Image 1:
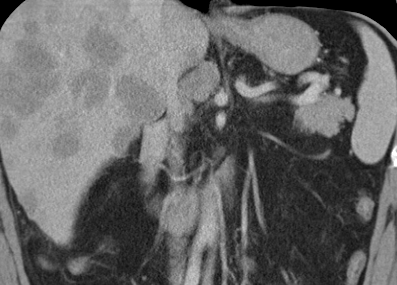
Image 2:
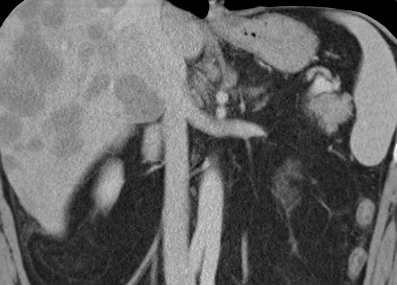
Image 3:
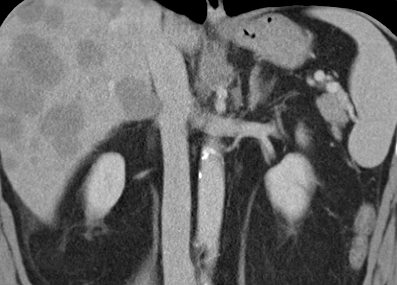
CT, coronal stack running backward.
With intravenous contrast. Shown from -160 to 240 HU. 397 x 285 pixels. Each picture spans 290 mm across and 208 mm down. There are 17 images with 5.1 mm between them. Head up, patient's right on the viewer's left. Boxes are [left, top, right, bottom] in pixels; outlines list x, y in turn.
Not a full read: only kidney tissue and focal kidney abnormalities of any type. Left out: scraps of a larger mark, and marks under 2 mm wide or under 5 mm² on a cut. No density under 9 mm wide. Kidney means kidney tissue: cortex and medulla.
Right kidney: first seen on image 2. Left kidney: first seen on image 3. Image 3: right kidney [84, 151, 127, 220]. No focal abnormality is marked on images 1 to 3.
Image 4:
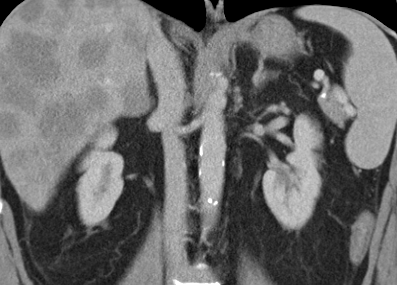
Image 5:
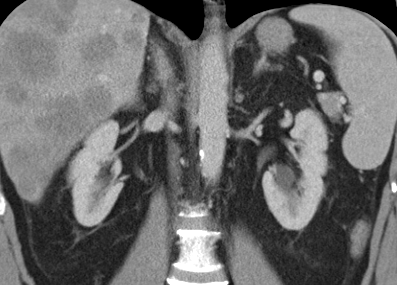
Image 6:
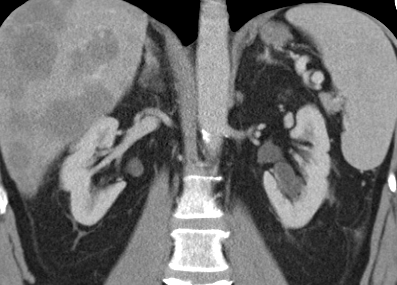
Image 5: right kidney [67, 119, 125, 229] and left kidney outline [304, 110, 320, 118, 323, 123, 328, 138, 328, 147, 325, 153, 328, 164, 323, 176, 324, 191, 317, 208, 307, 226, 303, 230, 294, 231, 285, 229, 270, 210, 263, 190, 263, 176, 267, 171, 275, 172, 277, 183, 281, 186, 282, 189, 296, 192, 298, 194, 299, 194, 302, 191, 300, 186, 301, 172, 297, 160, 301, 148, 300, 145, 291, 136, 291, 132, 295, 126, 297, 114]. Marked area at the sinus of the left kidney, on images 5 to 6, widest on image 5 at [276, 165, 295, 183]; as with every area marked in the sinus, lesion and collecting system are not told apart; about 5 HU inside, close to water in density. Another marked area on the left continues beyond image 6.
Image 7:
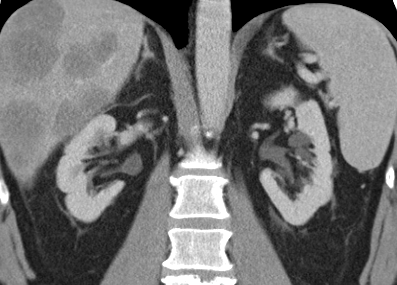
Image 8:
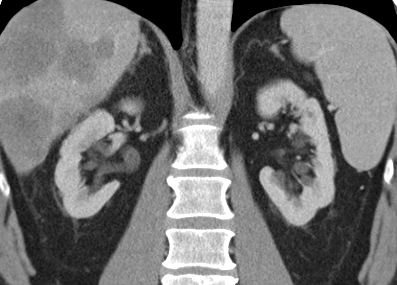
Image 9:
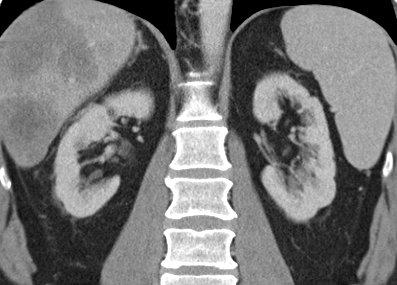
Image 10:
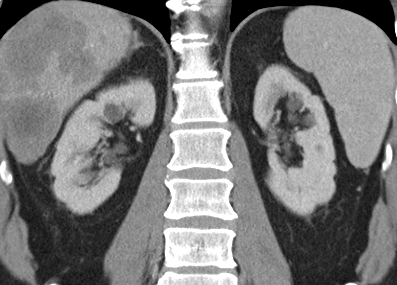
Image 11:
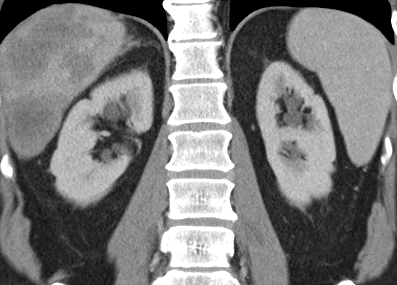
Image 7: right kidney [55, 112, 126, 224] and left kidney outline [288, 88, 296, 92, 297, 97, 301, 102, 313, 100, 319, 106, 325, 121, 326, 129, 328, 131, 330, 141, 330, 154, 333, 162, 332, 193, 326, 204, 319, 208, 311, 219, 303, 226, 292, 226, 284, 220, 277, 210, 277, 208, 270, 200, 260, 180, 261, 173, 265, 169, 270, 169, 277, 175, 277, 181, 280, 187, 292, 200, 295, 200, 302, 192, 304, 186, 310, 181, 310, 175, 313, 165, 312, 160, 314, 157, 312, 150, 314, 146, 309, 138, 299, 132, 296, 118, 296, 110, 291, 106, 286, 108, 271, 108, 267, 104, 268, 99, 272, 95]. Area marked in the left renal sinus, seen from image 6 to 7; on image 7 it is at [297, 150, 311, 158]. Marked area at the sinus of the left kidney, on image 8 at [293, 161, 309, 177]. Marked area at the sinus of the left kidney, on images 6 to 8, widest on image 7 at [289, 134, 307, 144]. Focal abnormality of the right kidney, anteromedial part, at the junction of the interpolar region and upper pole, 17 x 15 mm, seen from image 9 to 11; on image 10 it is at [102, 102, 128, 124]; mean about 15 HU, darker than the nearby kidney tissue (about 105 HU).
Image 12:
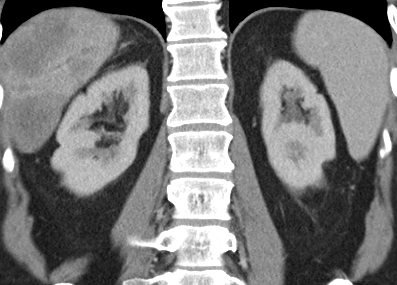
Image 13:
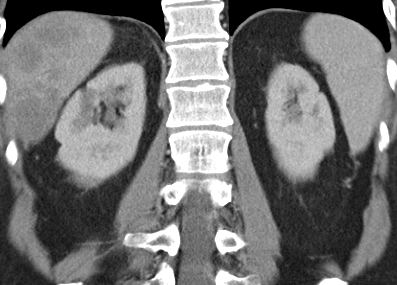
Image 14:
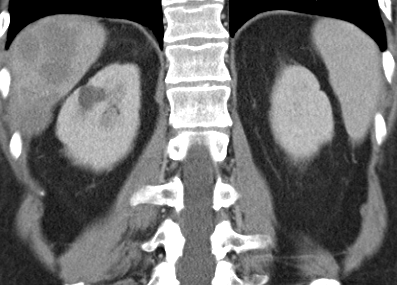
Image 14: right kidney outline [115, 62, 133, 64, 139, 70, 141, 93, 139, 127, 128, 154, 119, 162, 116, 163, 111, 169, 103, 172, 95, 172, 91, 169, 85, 168, 75, 163, 72, 158, 68, 155, 66, 152, 65, 145, 57, 134, 58, 119, 59, 114, 66, 100, 77, 89, 80, 89, 78, 98, 80, 110, 83, 113, 85, 113, 90, 110, 95, 103, 103, 101, 107, 96, 105, 91, 102, 88, 95, 88, 89, 86, 88, 83, 99, 71, 109, 64] and left kidney [268, 63, 336, 164]. The right kidney shows a marked area that goes on past image 14.
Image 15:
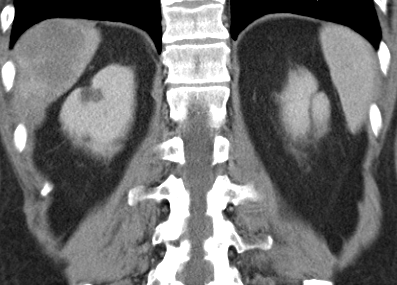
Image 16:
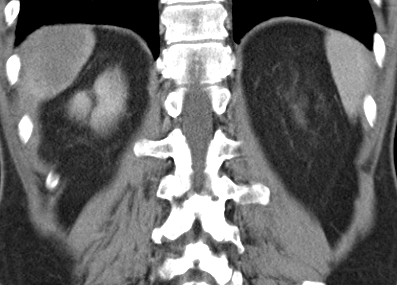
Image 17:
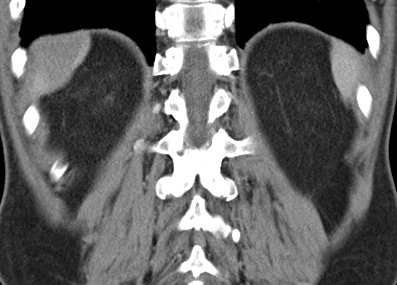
On image 16, right kidney [69, 70, 127, 130]. 24 x 19 mm focal abnormality of the right kidney, posterolateral upper pole, on images 13 to 15, widest on image 14 at [77, 84, 108, 115]; attenuation near 15 HU, lower than the kidney tissue beside it (about 110 HU). Left kidney: last seen on image 15. Right kidney: last seen on image 16.
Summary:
Right kidney: about 13.5 cm long, about 170 mL of kidney tissue, two marked areas.
The left kidney measures about 13 cm from pole to pole (tissue volume about 170 mL), with four marked areas.